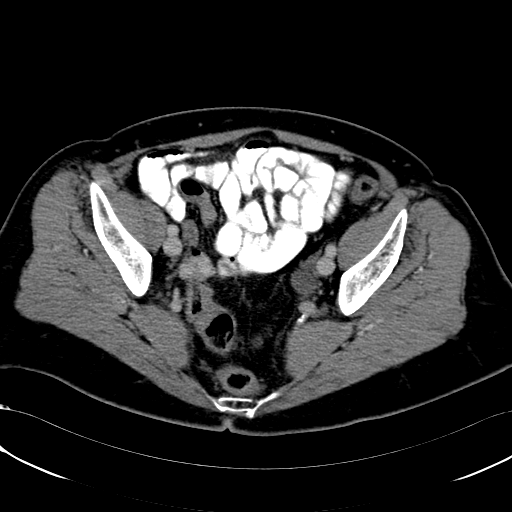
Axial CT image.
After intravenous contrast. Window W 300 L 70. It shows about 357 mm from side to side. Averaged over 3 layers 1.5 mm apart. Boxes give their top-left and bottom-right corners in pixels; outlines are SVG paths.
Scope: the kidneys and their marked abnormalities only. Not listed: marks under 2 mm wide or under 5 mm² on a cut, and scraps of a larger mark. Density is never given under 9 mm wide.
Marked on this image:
This slice is about 8 cm below the level of the kidneys and shows no kidney.